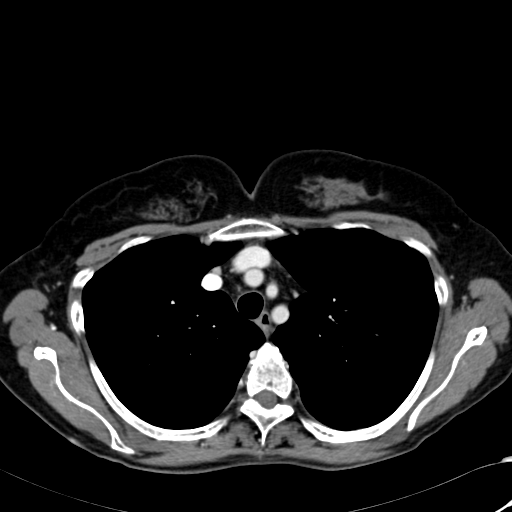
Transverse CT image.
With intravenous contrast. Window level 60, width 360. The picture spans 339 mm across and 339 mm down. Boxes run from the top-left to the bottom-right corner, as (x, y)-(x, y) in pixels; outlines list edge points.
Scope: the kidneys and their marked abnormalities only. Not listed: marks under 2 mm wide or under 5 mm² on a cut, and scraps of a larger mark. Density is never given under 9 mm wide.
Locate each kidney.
This slice is roughly 21 cm above the level of the kidney and shows no kidney.
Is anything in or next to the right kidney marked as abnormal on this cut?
No.
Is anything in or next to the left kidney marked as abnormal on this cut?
No.